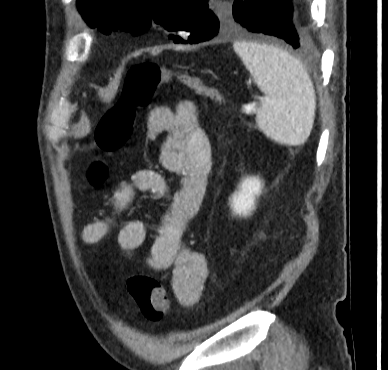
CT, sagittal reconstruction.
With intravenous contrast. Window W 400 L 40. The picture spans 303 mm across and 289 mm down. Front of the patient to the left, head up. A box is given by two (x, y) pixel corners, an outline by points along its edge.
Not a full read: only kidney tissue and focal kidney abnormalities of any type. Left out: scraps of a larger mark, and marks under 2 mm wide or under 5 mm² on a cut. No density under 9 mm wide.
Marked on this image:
Left kidney tissue: (228, 175)-(265, 220).
No lesion is recorded in the left kidney on this cut.